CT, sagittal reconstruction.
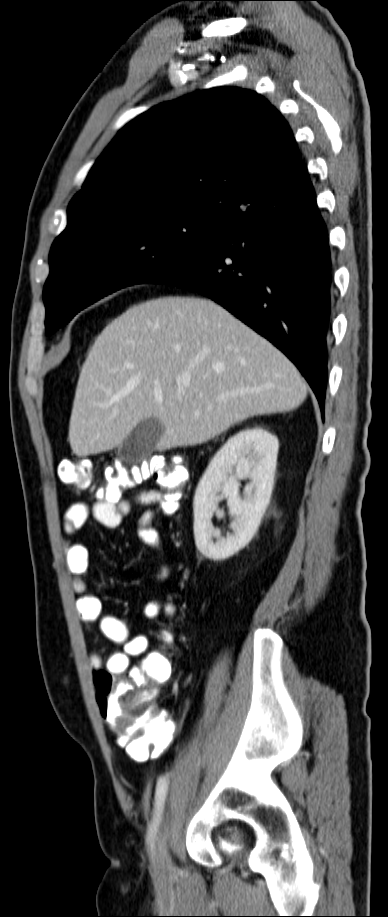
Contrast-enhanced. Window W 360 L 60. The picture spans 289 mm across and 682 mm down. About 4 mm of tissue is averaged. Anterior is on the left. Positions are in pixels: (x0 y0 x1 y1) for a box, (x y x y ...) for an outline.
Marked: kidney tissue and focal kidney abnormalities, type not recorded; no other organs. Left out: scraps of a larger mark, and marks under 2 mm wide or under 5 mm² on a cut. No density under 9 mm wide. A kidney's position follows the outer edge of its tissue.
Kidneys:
Right kidney tissue: outline (248 429 262 429 270 433 279 441 279 449 277 452 277 463 275 466 274 482 271 491 269 506 258 528 258 532 252 538 252 540 247 546 242 548 239 552 230 556 226 560 208 560 199 552 196 547 196 542 194 538 194 496 202 475 208 467 211 460 231 438).
The right kidney shows no marked focal abnormality here.